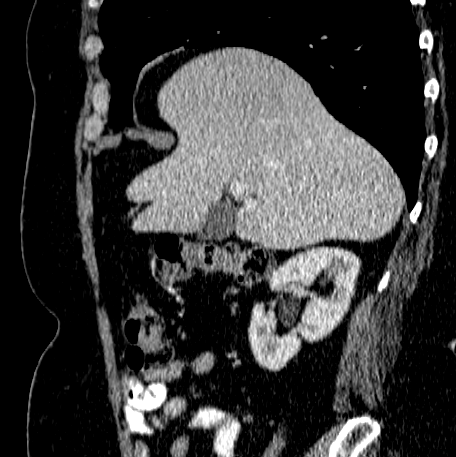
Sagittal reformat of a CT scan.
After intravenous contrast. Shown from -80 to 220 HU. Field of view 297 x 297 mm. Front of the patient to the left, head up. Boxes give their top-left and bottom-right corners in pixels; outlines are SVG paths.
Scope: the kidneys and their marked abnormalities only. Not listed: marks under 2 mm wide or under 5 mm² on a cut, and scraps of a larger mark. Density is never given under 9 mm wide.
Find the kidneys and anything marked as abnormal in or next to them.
Right kidney tissue: outline M316 247H342L360 259V270L358 273V278L355 283L354 293L350 306L339 325L334 330H332L330 334L324 339L321 341H315L313 343L305 339H303L299 345L298 352L295 357L292 358L284 367L279 371H265L257 363L250 345L249 330L252 321L253 310L259 302L264 303L265 310L274 317V333L276 335L281 336L284 334H297L299 331V326L302 322V317L308 305L313 300V298H323L329 295L333 287V281L323 272L316 278L311 285L308 290V294L299 295L289 288H271V275L274 270H277L284 264L285 261L289 260L292 256H296L303 251L314 249Z.
No lesion is recorded in the right kidney on this cut.